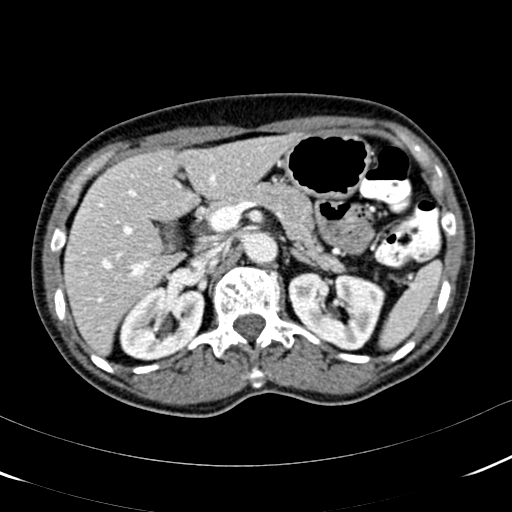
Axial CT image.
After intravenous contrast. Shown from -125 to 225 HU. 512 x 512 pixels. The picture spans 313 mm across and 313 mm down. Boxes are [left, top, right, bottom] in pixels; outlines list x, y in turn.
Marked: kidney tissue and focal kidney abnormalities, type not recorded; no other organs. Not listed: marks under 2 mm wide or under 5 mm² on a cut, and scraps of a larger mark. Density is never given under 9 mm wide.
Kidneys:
Right kidney [119, 288, 206, 362]. Left kidney tissue: [287, 271, 386, 352].
No focal abnormality is marked in either kidney on this image.